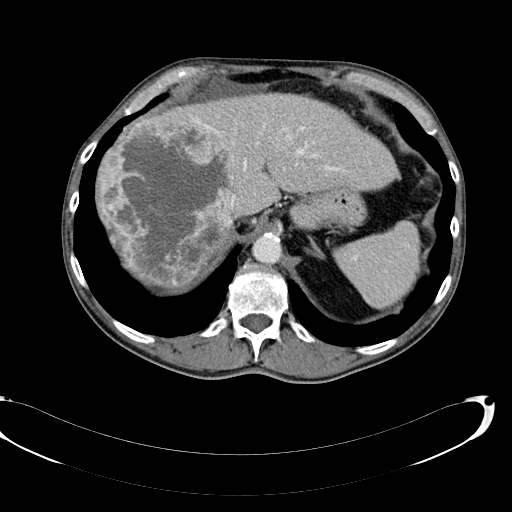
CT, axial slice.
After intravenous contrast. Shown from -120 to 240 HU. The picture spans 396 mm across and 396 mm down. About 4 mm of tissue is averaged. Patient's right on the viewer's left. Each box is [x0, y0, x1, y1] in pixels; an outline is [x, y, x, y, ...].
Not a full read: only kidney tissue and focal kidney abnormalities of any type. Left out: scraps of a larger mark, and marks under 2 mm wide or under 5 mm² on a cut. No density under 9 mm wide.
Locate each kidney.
The slice lies above the level of the kidney, by less than 3 cm; no kidney tissue is cut.
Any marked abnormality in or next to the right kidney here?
No.
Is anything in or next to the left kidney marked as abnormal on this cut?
No.